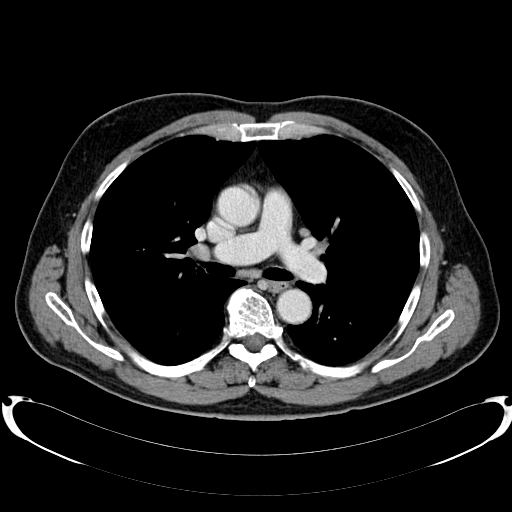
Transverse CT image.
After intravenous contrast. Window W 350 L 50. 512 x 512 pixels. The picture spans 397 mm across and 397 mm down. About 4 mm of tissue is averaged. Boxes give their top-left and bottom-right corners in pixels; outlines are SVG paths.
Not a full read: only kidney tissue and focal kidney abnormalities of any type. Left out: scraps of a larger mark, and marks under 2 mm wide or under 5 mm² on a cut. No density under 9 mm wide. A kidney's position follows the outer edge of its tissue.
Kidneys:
This slice is about 17 cm above the level of the kidneys and shows no kidney.